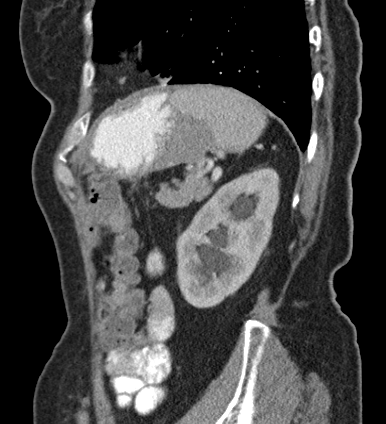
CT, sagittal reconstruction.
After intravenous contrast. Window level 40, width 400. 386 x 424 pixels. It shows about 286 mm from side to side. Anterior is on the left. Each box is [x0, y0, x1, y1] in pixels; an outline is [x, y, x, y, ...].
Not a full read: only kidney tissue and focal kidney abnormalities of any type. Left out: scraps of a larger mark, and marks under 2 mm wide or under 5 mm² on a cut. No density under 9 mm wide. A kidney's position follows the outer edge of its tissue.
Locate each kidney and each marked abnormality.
Left kidney tissue: outline [262, 169, 274, 171, 278, 176, 279, 201, 273, 218, 271, 236, 268, 246, 260, 258, 256, 268, 240, 288, 232, 294, 226, 296, 220, 303, 216, 305, 207, 308, 196, 308, 187, 300, 186, 295, 183, 293, 178, 283, 177, 241, 200, 210, 222, 187, 244, 174].
The left kidney shows no marked focal lesion here.